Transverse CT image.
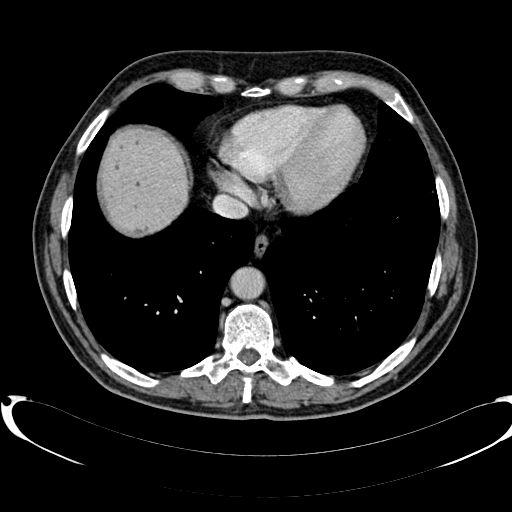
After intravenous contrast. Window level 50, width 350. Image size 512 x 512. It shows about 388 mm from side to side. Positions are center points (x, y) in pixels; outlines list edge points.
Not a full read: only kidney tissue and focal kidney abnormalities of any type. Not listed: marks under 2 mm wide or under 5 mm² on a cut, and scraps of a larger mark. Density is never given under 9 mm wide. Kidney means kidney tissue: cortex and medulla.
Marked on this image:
No kidney is on this slice, which lies roughly 9 cm above the level of the kidneys.